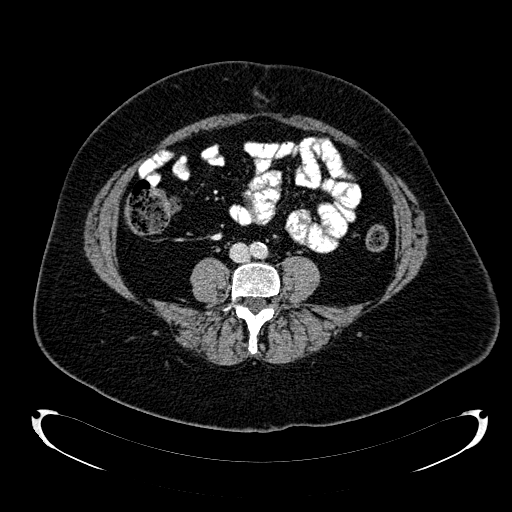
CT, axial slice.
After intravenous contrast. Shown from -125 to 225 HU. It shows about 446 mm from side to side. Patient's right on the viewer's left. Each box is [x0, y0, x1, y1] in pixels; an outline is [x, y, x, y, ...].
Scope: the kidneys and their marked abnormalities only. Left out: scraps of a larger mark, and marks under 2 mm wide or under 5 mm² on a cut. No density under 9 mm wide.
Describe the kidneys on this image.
The slice lies below the level of the kidneys, by less than 3 cm; no kidney tissue is cut.